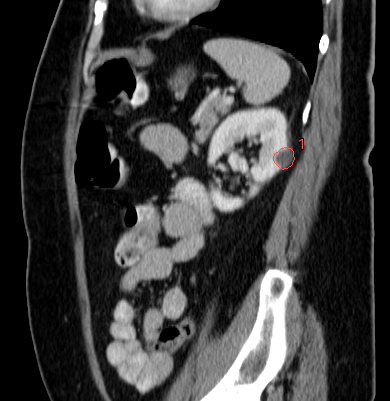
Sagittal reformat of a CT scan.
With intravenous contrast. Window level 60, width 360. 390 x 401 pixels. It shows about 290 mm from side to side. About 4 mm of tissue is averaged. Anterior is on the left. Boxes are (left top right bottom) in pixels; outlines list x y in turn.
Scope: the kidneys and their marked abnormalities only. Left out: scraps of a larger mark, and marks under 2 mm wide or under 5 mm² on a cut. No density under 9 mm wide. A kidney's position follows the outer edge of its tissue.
Left kidney tissue: in three parts, outline (258 108 275 108 285 116 289 125 291 149 282 150 275 158 276 162 281 167 284 168 283 171 272 179 268 179 260 184 257 191 254 195 250 196 249 190 253 185 252 170 261 152 260 138 258 136 247 136 239 141 233 151 230 151 223 155 216 163 210 162 209 151 211 140 215 132 225 119 237 111 247 111), outline (214 187 219 191 223 192 226 195 242 197 243 198 242 205 239 208 237 208 231 212 220 211 216 207 215 201 212 194 212 190) and outline (234 156 241 156 246 161 246 164 249 168 248 171 237 171 234 169 231 165 231 160).
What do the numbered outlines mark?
1. The left kidney has a focal lesion of 14 by 13 mm, posterior part, attenuation near 20 HU, darker than the nearby kidney tissue (about 150 HU).